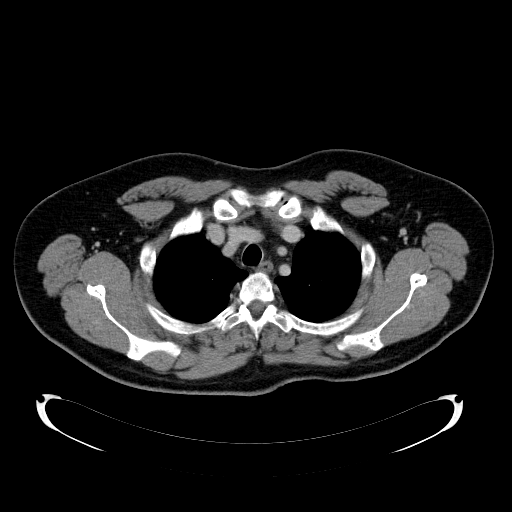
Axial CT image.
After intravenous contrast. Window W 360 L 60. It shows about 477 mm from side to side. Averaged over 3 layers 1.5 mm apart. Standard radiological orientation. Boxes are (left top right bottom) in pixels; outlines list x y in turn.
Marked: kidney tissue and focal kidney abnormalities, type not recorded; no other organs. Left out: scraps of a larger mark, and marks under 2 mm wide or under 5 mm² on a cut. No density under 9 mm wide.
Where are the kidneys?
No kidney is on this slice, which lies about 22 cm above the level of the kidneys.
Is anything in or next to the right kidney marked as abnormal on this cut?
No.
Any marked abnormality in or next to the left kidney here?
No.